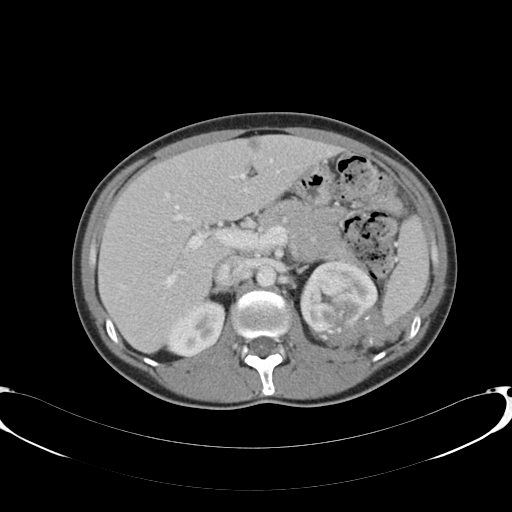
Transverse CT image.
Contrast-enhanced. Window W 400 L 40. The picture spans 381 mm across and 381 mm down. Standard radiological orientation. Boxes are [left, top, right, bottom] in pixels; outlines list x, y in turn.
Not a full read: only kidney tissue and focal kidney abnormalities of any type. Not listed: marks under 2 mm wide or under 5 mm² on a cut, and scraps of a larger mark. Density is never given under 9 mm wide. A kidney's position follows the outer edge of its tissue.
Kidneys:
The right renal parenchyma is at [166, 300, 227, 358], at the level of its upper pole. Left kidney tissue: outline [326, 262, 351, 264, 359, 268, 370, 278, 375, 286, 377, 291, 377, 299, 374, 306, 367, 312, 367, 314, 361, 320, 355, 322, 351, 322, 351, 319, 355, 316, 357, 312, 357, 307, 353, 304, 340, 302, 335, 309, 335, 313, 329, 314, 327, 312, 325, 314, 325, 319, 334, 327, 320, 334, 315, 334, 310, 331, 304, 317, 302, 310, 302, 298, 309, 279, 315, 270].
| Finding | Site and notes | Size | Density | Location |
|---|---|---|---|---|
| abnormality, left kidney | posterolateral part | 6.6 x 3.7 cm | mean about 70 HU, lower than the kidney tissue beside it (about 135 HU) | outline [339, 302, 354, 304, 357, 306, 357, 313, 355, 317, 351, 320, 351, 322, 360, 320, 367, 313, 368, 310, 374, 308, 382, 314, 384, 322, 389, 325, 401, 321, 407, 323, 399, 331, 399, 335, 396, 340, 393, 342, 383, 343, 383, 345, 380, 347, 368, 347, 367, 349, 364, 349, 359, 347, 326, 345, 319, 334, 334, 326, 325, 320, 325, 313, 335, 313, 335, 308] |
The right kidney shows no marked abnormality here.